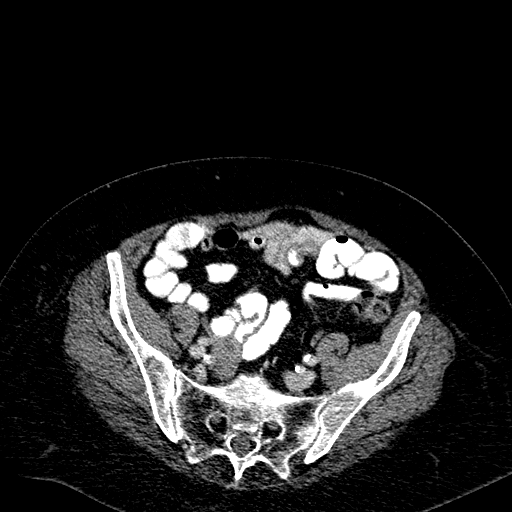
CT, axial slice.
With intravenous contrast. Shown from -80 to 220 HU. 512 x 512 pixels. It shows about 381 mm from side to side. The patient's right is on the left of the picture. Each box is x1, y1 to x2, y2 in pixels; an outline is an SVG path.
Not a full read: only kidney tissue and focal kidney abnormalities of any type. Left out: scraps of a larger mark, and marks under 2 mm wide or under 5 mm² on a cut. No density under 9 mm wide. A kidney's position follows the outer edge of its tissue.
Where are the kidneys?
No kidney is on this slice, which lies roughly 8 cm below the level of the kidneys.
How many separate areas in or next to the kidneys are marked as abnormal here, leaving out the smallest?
None.